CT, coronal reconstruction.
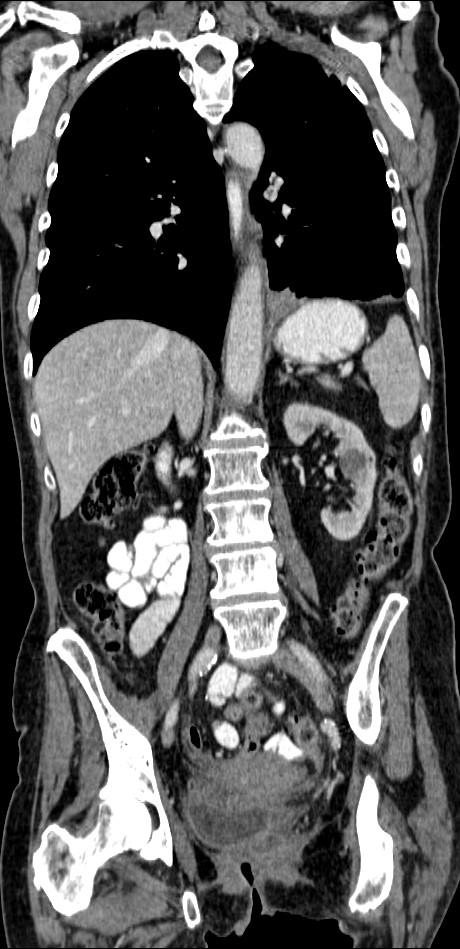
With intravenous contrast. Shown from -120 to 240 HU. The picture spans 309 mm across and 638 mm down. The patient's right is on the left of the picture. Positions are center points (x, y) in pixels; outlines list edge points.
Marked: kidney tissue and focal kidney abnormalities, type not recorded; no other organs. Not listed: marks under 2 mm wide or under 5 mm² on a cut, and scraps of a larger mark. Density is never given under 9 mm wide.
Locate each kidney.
The right kidney is not seen on this cut. Left kidney tissue: outline (292, 404) (308, 404) (316, 409) (324, 409) (338, 417) (345, 418) (352, 422) (361, 431) (365, 441) (371, 447) (374, 453) (374, 456) (371, 456) (369, 458) (371, 461) (376, 461) (376, 480) (373, 492) (373, 504) (371, 506) (370, 513) (361, 528) (361, 531) (352, 540) (336, 540) (327, 531) (326, 527) (322, 522) (321, 513) (325, 507) (331, 507) (334, 511) (347, 509) (349, 507) (349, 503) (352, 500) (355, 493) (352, 489) (351, 479) (348, 474) (355, 473) (357, 469) (363, 469) (368, 460) (363, 453) (360, 453) (355, 449) (348, 451) (344, 455) (344, 457) (340, 458) (337, 445) (339, 443) (339, 441) (334, 434) (324, 426) (317, 427) (304, 444) (300, 446) (295, 446) (292, 444) (291, 441) (288, 439) (284, 426) (285, 414) (287, 409).
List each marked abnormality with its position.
19 x 16 mm focal abnormality of the left kidney, mid portion, at center (353, 461); attenuation near 30 HU, hypodense to the adjacent parenchyma (110 HU).
Focal abnormality of the left kidney, at center (371, 458); under 5 mm on this cut.